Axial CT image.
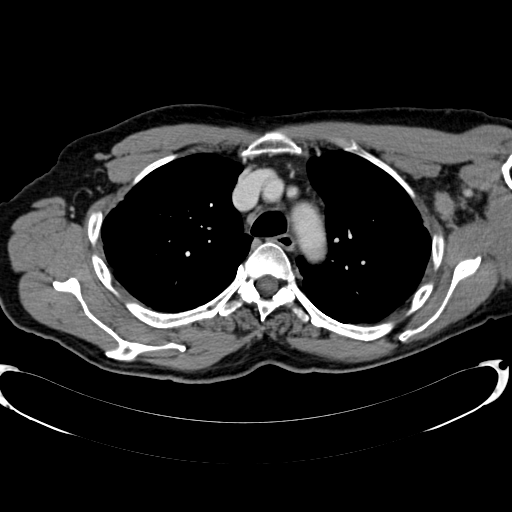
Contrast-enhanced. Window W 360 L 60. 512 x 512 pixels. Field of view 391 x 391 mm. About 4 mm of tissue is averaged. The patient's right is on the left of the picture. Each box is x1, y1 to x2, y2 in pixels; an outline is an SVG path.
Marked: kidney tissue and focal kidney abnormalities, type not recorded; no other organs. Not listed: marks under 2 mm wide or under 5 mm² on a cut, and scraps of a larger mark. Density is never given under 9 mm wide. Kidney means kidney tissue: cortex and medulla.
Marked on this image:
No kidney is on this slice, which lies roughly 22 cm above the level of the kidneys.